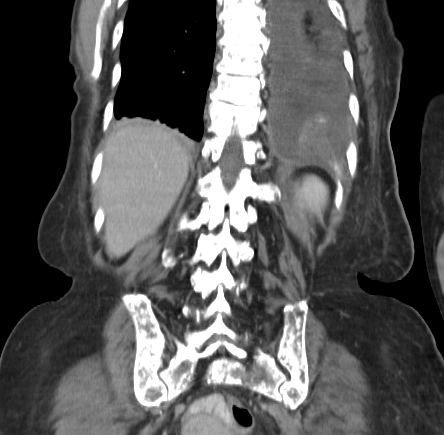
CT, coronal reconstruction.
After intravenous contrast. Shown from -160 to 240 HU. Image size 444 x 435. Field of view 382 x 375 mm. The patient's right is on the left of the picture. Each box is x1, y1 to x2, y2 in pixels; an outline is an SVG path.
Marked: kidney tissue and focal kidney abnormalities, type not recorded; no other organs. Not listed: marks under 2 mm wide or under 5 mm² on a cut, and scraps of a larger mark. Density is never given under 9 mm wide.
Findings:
The right kidney is not seen on this cut. Left kidney tissue: x1=296 y1=173 x2=332 y2=213.
No lesion is recorded in the left kidney on this cut.